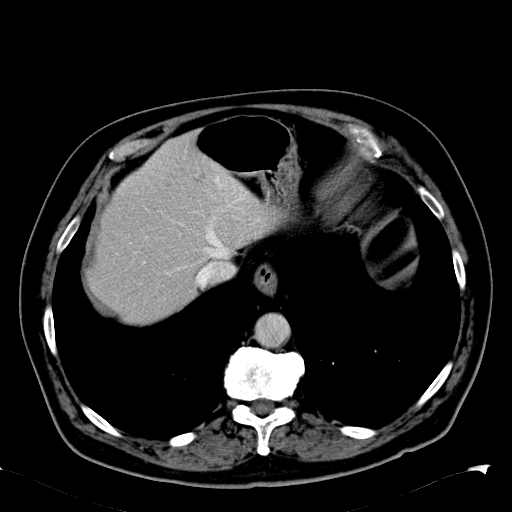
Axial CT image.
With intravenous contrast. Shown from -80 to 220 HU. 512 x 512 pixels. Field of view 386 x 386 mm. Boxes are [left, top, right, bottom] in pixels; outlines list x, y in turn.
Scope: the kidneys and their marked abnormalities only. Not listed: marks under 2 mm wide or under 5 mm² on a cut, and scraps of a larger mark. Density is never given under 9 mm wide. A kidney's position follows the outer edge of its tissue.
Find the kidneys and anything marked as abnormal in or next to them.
The slice lies above the level of the kidney, by about 7 cm; no kidney tissue is cut.